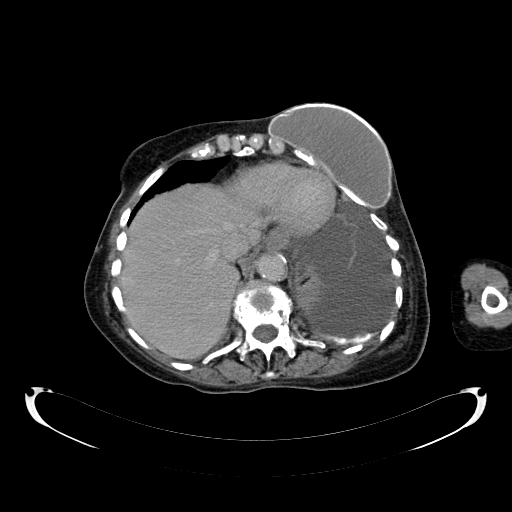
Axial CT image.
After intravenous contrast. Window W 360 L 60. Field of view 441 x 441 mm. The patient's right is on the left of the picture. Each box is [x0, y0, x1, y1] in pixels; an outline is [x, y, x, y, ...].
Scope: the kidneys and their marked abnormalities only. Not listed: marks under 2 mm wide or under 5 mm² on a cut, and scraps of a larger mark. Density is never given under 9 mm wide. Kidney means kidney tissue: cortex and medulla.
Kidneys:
This slice is less than 3 cm above the level of the kidneys and shows no kidney.